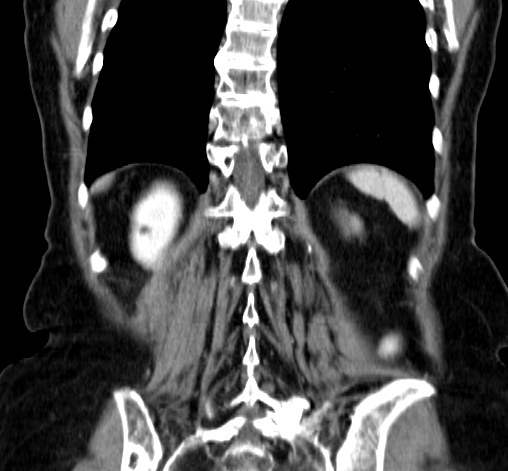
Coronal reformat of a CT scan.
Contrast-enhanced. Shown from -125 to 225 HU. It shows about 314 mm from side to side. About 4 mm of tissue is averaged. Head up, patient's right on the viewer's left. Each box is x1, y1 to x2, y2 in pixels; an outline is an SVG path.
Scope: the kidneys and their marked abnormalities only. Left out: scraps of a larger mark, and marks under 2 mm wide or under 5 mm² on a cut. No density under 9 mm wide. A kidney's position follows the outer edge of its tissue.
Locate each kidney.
Right kidney tissue: outline M161 185L173 190L179 200V218L174 236L163 257L155 265L147 266L138 262L132 254L134 213L139 203L152 190Z. Left kidney x1=349 y1=217 x2=362 y2=233.
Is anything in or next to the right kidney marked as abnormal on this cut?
Yes. Lesion of the right kidney, mid portion, 6 by 6 mm, at x1=139 y1=224 x2=151 y2=236.
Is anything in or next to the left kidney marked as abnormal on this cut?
No. The left kidney shows no marked lesion here.